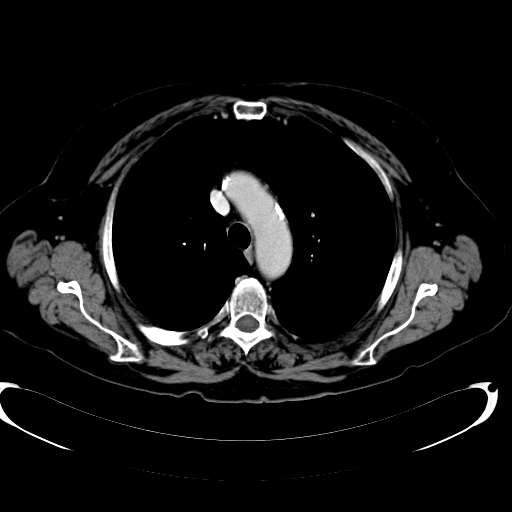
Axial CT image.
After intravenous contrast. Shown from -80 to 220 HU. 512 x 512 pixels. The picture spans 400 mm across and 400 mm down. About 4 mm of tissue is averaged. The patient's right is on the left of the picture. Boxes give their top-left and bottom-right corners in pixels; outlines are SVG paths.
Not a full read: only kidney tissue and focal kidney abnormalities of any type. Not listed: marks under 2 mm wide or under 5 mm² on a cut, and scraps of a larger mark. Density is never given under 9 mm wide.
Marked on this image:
This slice is roughly 23 cm above the level of the kidneys and shows no kidney.